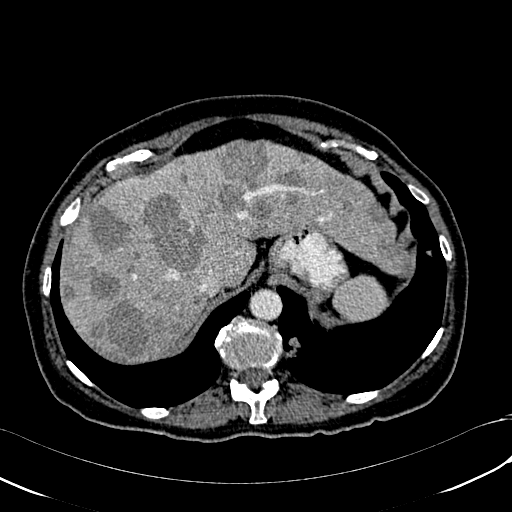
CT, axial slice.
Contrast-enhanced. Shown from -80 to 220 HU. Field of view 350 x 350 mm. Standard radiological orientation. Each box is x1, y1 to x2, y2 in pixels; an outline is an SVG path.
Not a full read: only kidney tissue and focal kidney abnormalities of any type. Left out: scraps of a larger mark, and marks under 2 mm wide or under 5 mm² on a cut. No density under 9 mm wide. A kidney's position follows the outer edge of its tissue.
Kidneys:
The slice lies above the level of the kidneys, by roughly 3 cm; no kidney tissue is cut.